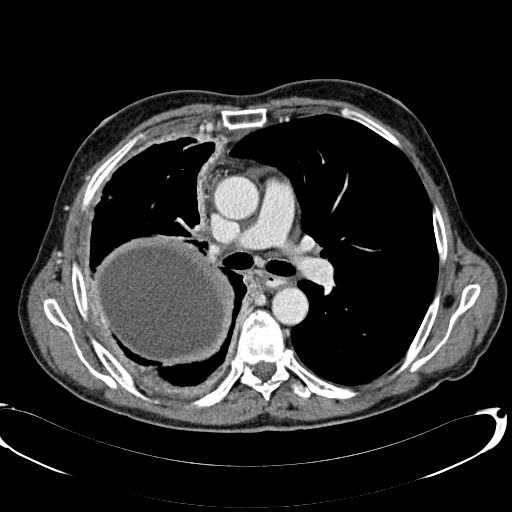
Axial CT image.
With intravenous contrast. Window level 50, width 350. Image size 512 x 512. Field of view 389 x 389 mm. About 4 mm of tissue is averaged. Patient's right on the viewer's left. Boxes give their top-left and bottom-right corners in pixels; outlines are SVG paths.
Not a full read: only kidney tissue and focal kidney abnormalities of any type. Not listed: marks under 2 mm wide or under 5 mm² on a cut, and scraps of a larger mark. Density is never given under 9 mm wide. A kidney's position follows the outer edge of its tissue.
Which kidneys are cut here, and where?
No kidney is on this slice, which lies roughly 16 cm above the level of the kidney.
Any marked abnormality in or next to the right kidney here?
No.
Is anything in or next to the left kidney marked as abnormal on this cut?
No.